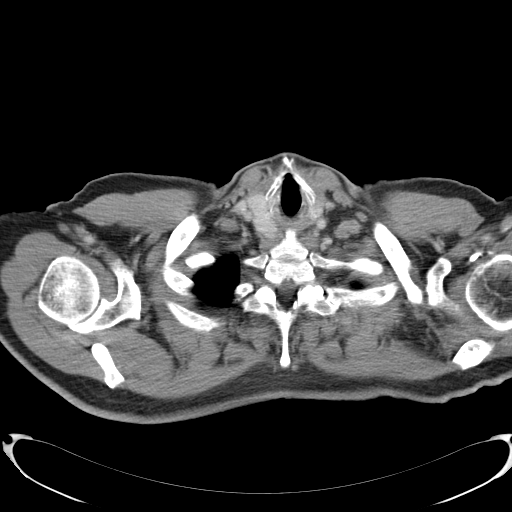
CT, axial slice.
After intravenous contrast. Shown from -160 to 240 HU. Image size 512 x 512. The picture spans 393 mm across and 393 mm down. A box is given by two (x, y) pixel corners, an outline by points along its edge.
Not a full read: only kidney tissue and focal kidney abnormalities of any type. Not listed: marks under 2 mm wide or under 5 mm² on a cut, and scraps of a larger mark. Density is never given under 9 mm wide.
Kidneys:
This slice is roughly 29 cm above the level of the kidneys and shows no kidney.